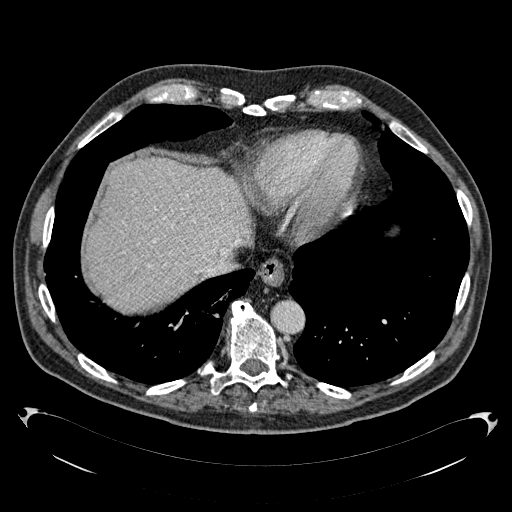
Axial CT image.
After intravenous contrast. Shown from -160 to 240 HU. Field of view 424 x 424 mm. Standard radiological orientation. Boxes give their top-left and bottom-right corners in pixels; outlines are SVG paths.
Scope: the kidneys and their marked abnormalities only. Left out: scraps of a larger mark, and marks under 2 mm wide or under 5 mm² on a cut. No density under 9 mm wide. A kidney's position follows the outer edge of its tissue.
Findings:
This slice is roughly 6 cm above the level of the kidney and shows no kidney.